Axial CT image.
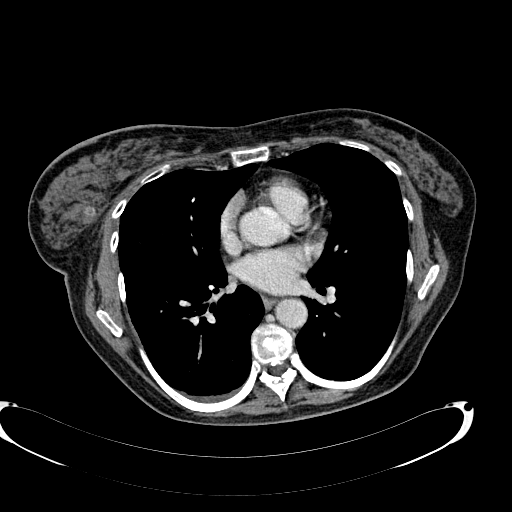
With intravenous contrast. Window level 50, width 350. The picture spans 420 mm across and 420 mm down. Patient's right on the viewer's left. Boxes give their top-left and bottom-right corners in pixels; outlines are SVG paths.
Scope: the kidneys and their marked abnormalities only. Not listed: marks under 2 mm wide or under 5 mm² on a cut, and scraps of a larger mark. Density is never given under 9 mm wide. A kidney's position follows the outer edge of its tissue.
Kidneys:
The slice lies above the level of the kidneys, by roughly 11 cm; no kidney tissue is cut.